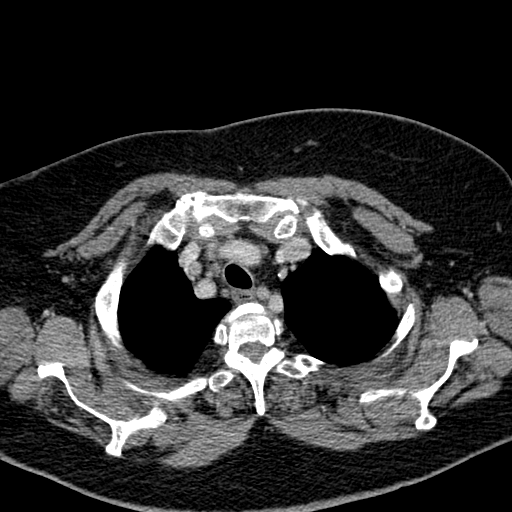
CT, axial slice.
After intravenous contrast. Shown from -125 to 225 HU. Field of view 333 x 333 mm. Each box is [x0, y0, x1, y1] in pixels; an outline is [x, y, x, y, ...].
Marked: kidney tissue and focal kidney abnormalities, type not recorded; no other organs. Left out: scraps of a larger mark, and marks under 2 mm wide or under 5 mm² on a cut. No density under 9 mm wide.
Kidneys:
The slice lies above the level of the kidneys, by about 22 cm; no kidney tissue is cut.